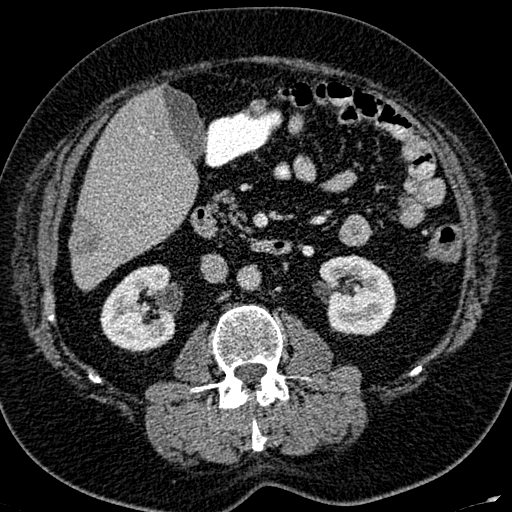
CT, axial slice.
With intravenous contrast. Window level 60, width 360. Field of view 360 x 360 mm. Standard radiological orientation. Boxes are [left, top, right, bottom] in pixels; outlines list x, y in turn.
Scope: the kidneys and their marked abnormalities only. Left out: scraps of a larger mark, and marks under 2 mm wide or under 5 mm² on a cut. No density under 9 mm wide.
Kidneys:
The right renal parenchyma is at [99, 264, 176, 353]. Left kidney tissue: [318, 254, 397, 336].
No abnormality is recorded in either kidney on this cut.